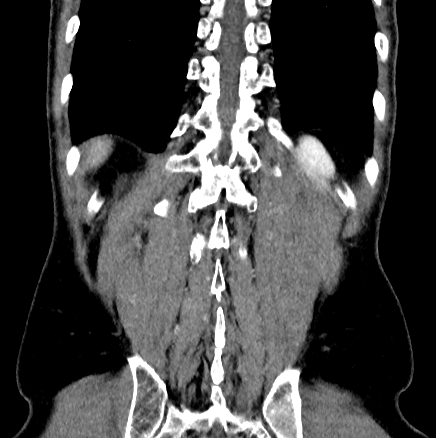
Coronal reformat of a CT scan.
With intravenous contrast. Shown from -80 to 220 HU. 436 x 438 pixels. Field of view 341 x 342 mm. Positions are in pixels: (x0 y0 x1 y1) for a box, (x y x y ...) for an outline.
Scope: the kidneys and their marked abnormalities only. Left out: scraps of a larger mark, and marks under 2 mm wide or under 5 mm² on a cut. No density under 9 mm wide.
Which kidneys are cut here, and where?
No right kidney on this image. The left renal parenchyma is at (298 134 337 180).
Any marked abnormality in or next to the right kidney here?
No.
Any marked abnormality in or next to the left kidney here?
No. No lesion is recorded in the left kidney on this cut.